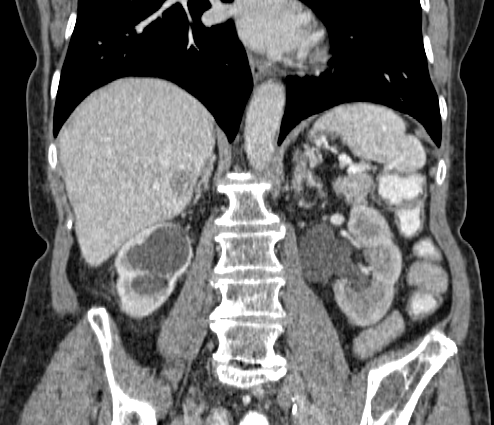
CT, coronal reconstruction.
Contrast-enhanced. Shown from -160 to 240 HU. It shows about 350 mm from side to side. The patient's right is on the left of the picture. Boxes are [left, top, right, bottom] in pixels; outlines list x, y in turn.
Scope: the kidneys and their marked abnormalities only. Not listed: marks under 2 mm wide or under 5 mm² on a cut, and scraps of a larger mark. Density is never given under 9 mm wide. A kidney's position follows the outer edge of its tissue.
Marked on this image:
Right kidney tissue: outline [156, 224, 176, 226, 163, 226, 157, 231, 154, 231, 140, 245, 139, 248, 137, 250, 133, 250, 128, 257, 129, 261, 137, 269, 147, 269, 148, 272, 140, 273, 138, 275, 138, 281, 135, 283, 135, 284, 139, 290, 139, 293, 160, 294, 162, 292, 162, 288, 166, 286, 165, 277, 167, 275, 172, 275, 177, 271, 177, 269, 184, 269, 181, 276, 176, 279, 177, 280, 173, 289, 173, 292, 163, 305, 144, 317, 135, 317, 129, 313, 125, 313, 121, 306, 118, 294, 118, 268, 115, 258, 117, 255, 117, 250, 123, 245, 137, 235, 140, 231, 150, 226, 154, 226]. Left kidney tissue: outline [352, 207, 372, 207, 375, 209, 384, 220, 386, 225, 389, 227, 390, 232, 393, 235, 393, 240, 401, 252, 401, 273, 395, 286, 396, 294, 394, 296, 391, 307, 381, 320, 374, 326, 371, 326, 369, 328, 357, 328, 354, 325, 354, 323, 351, 322, 341, 311, 335, 299, 335, 283, 340, 279, 346, 279, 352, 286, 352, 288, 357, 292, 361, 292, 364, 290, 372, 280, 372, 275, 368, 271, 369, 262, 366, 260, 365, 253, 359, 248, 355, 247, 353, 243, 354, 238, 348, 231, 349, 218].